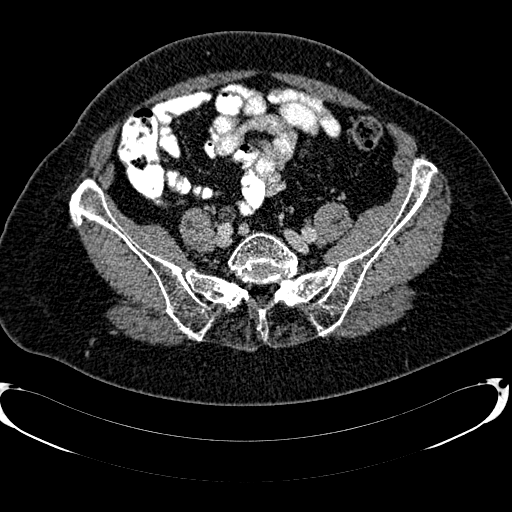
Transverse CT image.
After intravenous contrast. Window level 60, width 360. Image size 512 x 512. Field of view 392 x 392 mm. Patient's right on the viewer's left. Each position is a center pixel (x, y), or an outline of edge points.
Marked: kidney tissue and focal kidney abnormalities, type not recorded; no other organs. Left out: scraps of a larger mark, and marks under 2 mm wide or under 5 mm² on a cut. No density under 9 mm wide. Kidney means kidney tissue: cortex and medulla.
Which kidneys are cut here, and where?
This slice is about 6 cm below the level of the kidneys and shows no kidney.
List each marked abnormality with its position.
None.